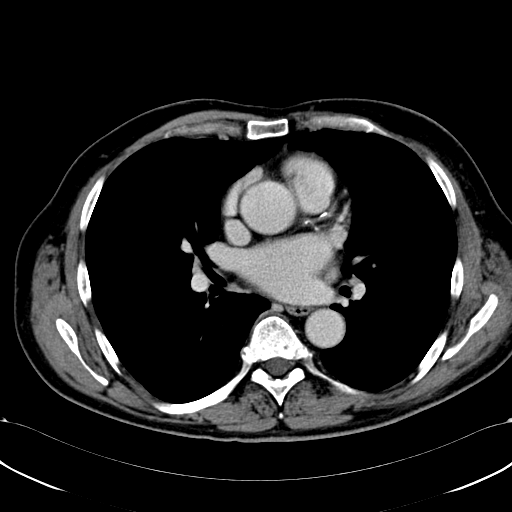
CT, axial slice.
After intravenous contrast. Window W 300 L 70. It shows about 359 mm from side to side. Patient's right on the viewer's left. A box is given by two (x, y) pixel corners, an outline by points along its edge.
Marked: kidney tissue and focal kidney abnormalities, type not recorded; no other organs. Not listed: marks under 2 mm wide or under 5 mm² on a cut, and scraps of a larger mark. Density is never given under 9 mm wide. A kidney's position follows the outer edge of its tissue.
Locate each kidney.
No kidney is on this slice, which lies roughly 15 cm above the level of the kidneys.
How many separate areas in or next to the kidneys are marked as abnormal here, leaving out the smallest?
None.